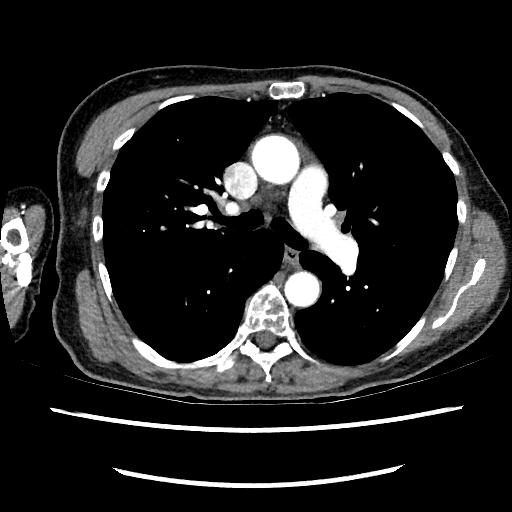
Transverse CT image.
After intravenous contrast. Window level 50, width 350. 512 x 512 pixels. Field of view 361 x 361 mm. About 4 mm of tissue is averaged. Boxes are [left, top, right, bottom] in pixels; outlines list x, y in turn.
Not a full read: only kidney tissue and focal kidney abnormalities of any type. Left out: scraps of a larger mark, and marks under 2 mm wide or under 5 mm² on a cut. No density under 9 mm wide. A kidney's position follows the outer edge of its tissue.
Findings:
The slice lies above the level of the kidneys, by roughly 12 cm; no kidney tissue is cut.